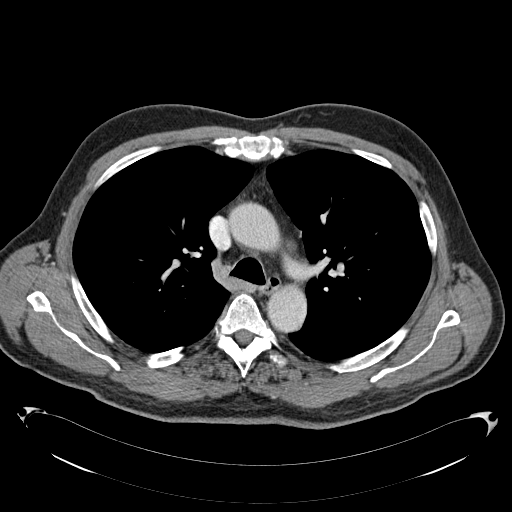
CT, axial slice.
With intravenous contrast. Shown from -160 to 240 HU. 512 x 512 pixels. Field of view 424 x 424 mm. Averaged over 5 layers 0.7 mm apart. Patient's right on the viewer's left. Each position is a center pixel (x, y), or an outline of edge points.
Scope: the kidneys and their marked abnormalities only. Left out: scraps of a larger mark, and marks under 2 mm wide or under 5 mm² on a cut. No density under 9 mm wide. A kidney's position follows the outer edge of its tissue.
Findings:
The slice lies above the level of the kidney, by roughly 18 cm; no kidney tissue is cut.